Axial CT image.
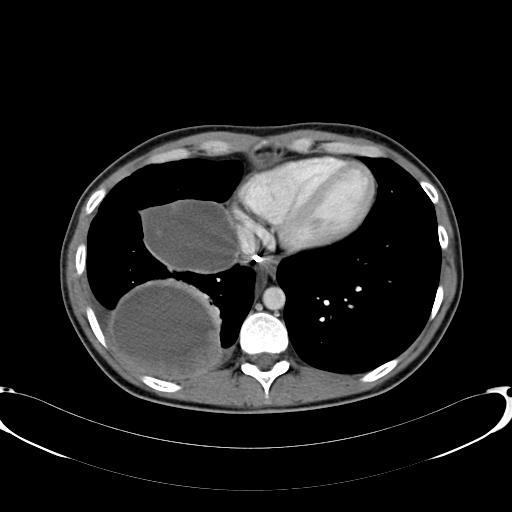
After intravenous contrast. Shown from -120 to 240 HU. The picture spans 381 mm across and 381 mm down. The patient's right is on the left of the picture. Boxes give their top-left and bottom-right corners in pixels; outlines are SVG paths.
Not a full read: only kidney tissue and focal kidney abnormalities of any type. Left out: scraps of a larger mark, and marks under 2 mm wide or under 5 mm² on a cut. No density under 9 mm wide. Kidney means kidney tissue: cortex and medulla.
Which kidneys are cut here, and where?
This slice is roughly 5 cm above the level of the kidneys and shows no kidney.
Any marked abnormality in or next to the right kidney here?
No.
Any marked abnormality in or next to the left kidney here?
No.